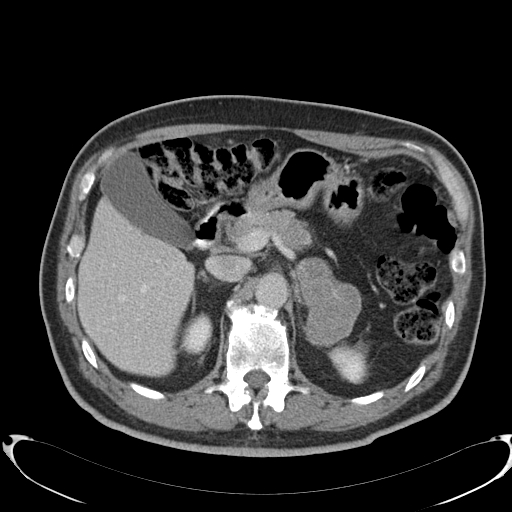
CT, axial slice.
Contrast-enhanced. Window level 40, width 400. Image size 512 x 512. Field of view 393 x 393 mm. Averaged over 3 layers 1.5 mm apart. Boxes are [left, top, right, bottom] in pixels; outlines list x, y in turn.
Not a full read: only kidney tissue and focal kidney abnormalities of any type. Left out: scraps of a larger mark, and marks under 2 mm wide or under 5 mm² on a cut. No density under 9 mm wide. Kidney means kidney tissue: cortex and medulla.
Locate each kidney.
Right kidney [179, 313, 213, 355], at the level of its upper pole. Left kidney [328, 347, 368, 385], at the level of its upper pole.
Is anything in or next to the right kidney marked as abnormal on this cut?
No. No focal abnormality is marked in the right kidney on this image.
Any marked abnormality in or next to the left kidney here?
No. The left kidney shows no marked lesion here.